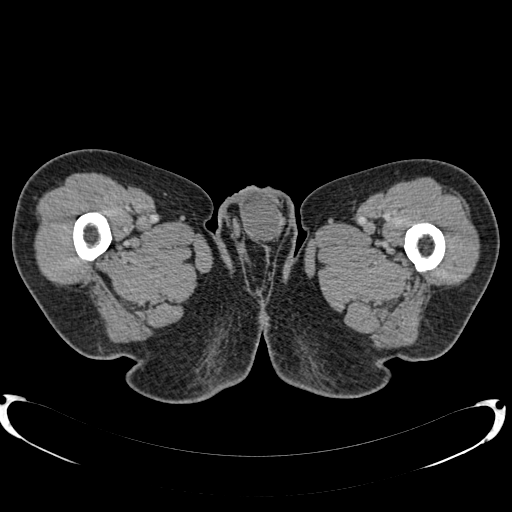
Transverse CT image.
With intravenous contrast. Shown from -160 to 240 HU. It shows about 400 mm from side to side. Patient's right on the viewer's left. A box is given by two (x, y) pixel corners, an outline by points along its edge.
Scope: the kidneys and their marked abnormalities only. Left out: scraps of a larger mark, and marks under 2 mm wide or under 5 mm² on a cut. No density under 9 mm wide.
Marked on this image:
The slice lies below the level of the kidneys, by roughly 27 cm; no kidney tissue is cut.